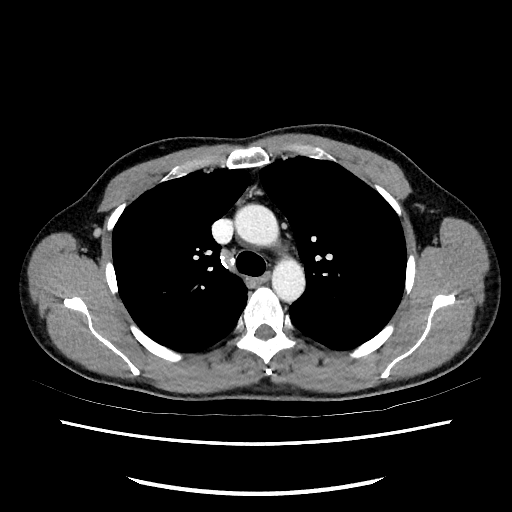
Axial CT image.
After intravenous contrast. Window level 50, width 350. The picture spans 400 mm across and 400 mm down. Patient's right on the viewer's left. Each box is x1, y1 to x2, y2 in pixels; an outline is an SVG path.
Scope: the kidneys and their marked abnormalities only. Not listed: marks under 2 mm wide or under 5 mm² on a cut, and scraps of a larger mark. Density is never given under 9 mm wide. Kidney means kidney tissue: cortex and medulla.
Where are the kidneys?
The slice lies above the level of the kidneys, by roughly 20 cm; no kidney tissue is cut.
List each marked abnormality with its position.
None.